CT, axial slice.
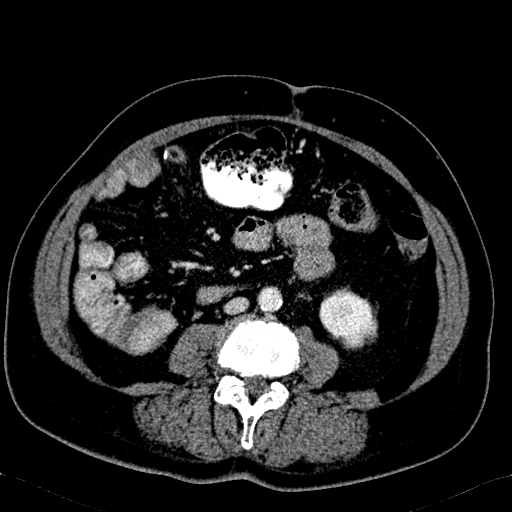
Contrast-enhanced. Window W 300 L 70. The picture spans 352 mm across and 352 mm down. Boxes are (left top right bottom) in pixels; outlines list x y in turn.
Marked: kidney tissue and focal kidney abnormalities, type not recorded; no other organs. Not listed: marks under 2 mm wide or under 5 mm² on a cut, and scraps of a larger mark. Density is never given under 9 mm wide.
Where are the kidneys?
No right kidney on this image. Left kidney tissue: outline (343 290 350 291 362 298 370 305 374 312 377 324 377 333 376 335 367 339 358 346 347 344 343 339 333 336 325 327 320 316 320 304 323 299 330 294), at the level of its lower pole.
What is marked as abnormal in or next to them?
No lesion is recorded in the left kidney on this cut.